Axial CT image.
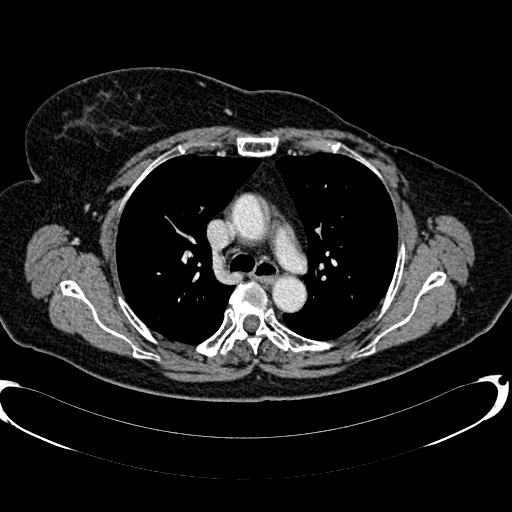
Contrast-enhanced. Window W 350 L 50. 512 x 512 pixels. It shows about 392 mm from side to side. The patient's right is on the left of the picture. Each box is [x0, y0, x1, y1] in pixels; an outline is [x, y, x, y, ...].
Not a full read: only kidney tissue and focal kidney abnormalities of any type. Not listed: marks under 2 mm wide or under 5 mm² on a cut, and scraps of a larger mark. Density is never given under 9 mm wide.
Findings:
No kidney is on this slice, which lies about 15 cm above the level of the kidneys.